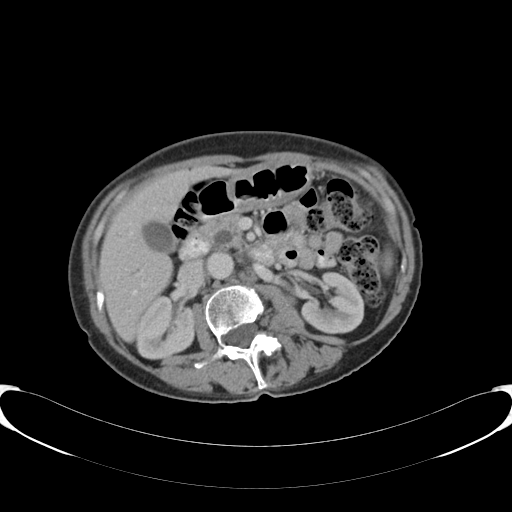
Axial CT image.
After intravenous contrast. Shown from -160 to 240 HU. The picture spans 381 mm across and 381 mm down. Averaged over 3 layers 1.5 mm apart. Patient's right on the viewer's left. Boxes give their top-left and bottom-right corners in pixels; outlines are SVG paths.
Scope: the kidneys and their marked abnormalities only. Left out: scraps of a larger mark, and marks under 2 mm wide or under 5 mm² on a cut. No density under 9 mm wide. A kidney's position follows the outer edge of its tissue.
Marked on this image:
Right kidney tissue: x1=135 y1=294 x2=197 y2=362. Left kidney tissue: x1=299 y1=270 x2=366 y2=336; the slice crosses its mid portion.
No focal abnormality is marked in either kidney on this image.